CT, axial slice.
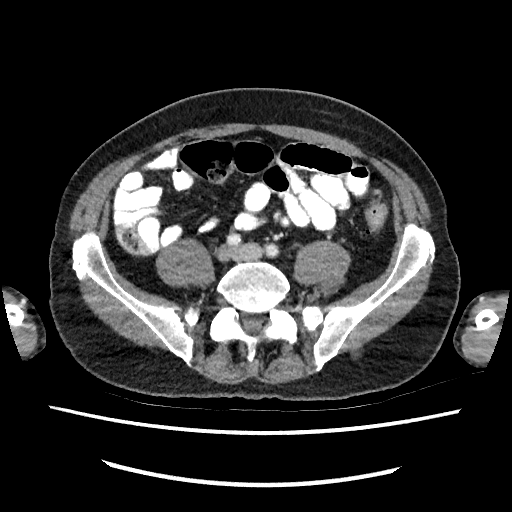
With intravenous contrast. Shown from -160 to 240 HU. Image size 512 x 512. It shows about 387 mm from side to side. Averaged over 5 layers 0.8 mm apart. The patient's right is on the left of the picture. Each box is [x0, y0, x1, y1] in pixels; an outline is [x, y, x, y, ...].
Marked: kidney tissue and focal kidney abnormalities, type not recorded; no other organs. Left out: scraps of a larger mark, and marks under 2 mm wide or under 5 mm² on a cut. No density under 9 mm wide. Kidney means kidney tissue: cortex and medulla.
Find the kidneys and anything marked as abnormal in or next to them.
No kidney is on this slice, which lies roughly 7 cm below the level of the kidney.